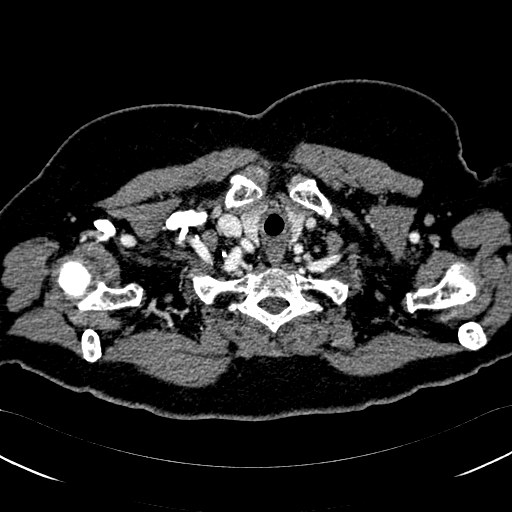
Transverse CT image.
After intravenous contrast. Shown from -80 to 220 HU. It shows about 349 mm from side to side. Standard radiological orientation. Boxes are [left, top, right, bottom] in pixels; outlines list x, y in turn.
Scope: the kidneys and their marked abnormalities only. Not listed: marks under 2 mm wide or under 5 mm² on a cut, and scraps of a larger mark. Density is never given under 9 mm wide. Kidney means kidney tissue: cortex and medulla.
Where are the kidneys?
The slice lies above the level of the kidneys, by roughly 21 cm; no kidney tissue is cut.
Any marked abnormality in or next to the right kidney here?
No.
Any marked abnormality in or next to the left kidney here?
No.